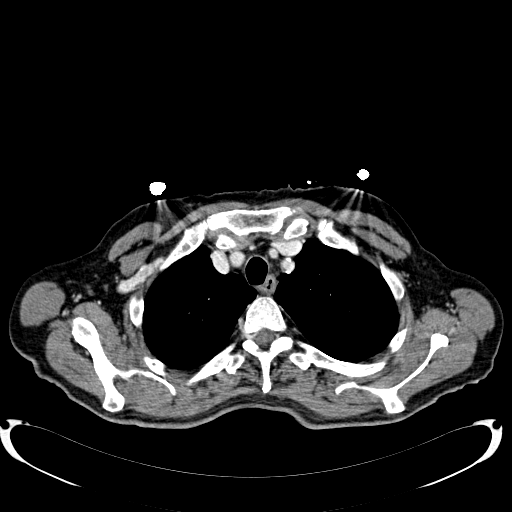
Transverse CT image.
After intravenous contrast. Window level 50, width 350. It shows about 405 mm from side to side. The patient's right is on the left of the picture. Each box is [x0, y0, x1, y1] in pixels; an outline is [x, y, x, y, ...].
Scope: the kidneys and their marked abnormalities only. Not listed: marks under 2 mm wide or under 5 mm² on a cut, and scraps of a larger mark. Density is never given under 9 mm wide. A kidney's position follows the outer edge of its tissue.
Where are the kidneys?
No kidney is on this slice, which lies about 25 cm above the level of the kidney.
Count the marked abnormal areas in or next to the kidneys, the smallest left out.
None.